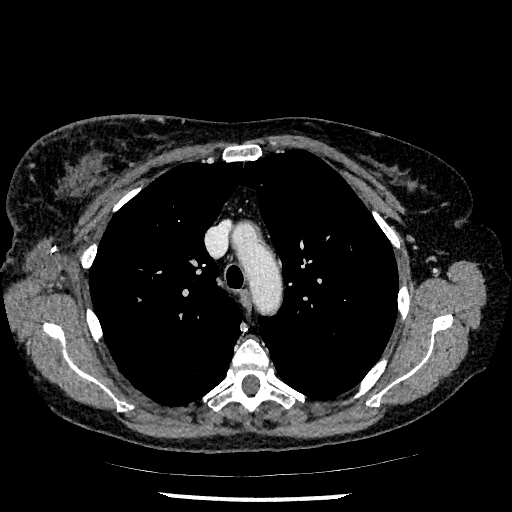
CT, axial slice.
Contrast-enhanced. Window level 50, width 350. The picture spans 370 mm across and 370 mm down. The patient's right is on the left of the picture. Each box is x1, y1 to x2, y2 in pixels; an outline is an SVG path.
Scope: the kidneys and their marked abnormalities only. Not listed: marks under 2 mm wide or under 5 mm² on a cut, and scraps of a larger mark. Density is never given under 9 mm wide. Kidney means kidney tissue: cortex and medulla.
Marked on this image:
No kidney is on this slice, which lies roughly 20 cm above the level of the kidneys.